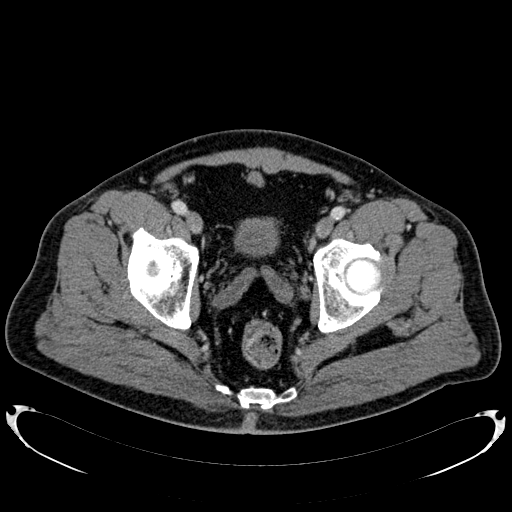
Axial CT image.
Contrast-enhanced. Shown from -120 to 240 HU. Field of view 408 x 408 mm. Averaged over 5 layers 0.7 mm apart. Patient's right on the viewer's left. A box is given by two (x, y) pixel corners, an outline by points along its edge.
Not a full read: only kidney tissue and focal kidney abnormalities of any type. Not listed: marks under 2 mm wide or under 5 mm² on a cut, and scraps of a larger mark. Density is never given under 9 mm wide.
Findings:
The slice lies below the level of the kidneys, by roughly 12 cm; no kidney tissue is cut.